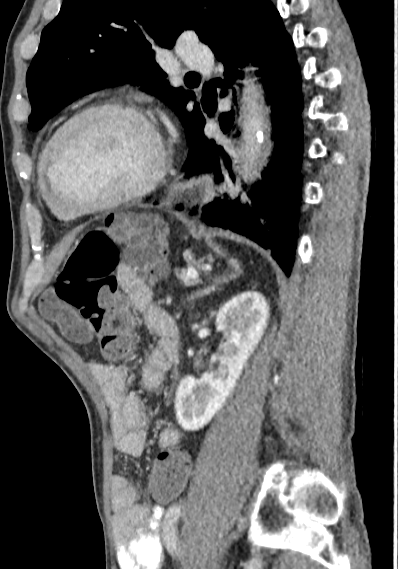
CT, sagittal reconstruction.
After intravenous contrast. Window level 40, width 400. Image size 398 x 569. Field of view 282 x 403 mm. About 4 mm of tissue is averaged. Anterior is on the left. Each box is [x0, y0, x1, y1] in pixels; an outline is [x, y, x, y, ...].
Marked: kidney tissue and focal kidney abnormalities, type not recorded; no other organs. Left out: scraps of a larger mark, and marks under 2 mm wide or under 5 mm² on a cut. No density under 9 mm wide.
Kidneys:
Left kidney tissue: [173, 288, 271, 432].
No lesion is recorded in the left kidney on this cut.